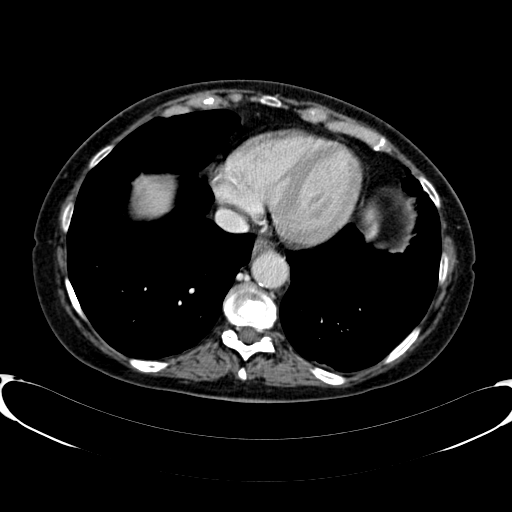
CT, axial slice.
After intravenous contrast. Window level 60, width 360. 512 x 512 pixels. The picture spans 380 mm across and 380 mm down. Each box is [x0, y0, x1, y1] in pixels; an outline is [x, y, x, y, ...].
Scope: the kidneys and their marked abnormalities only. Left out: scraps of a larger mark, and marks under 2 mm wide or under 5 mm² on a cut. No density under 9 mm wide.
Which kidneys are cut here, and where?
This slice is roughly 10 cm above the level of the kidney and shows no kidney.
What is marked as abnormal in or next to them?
None.